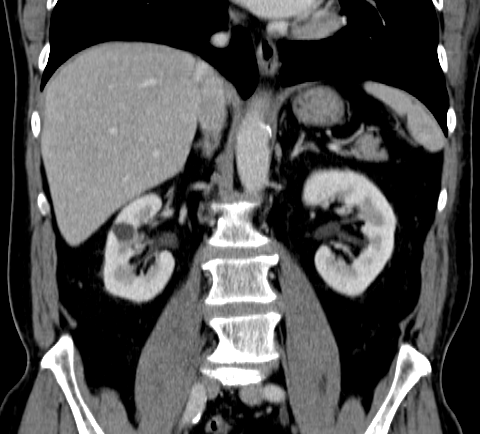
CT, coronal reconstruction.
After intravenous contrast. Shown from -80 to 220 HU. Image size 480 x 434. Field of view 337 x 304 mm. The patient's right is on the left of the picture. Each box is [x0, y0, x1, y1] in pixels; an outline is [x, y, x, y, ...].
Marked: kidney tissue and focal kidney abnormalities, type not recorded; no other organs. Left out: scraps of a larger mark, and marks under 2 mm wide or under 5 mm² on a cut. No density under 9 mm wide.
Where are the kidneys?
Right kidney tissue: outline [148, 194, 158, 195, 161, 199, 161, 207, 153, 219, 141, 228, 139, 232, 139, 243, 133, 249, 133, 254, 129, 260, 129, 262, 138, 274, 144, 273, 154, 262, 159, 251, 168, 250, 172, 254, 174, 267, 169, 280, 160, 293, 149, 301, 133, 302, 121, 297, 116, 297, 110, 293, 105, 287, 103, 276, 105, 262, 105, 248, 110, 231, 116, 236, 117, 240, 120, 242, 126, 242, 133, 237, 136, 231, 132, 225, 125, 221, 121, 221, 119, 223, 115, 223, 115, 220, 122, 209, 130, 202, 143, 195]. The left renal parenchyma is at [301, 169, 398, 299].
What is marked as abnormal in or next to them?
17 by 15 mm abnormality of the right kidney, mid portion, at [111, 219, 137, 243]; average density 15 HU, darker than the nearby kidney tissue (about 125 HU).
No abnormality is recorded in the left kidney on this cut.